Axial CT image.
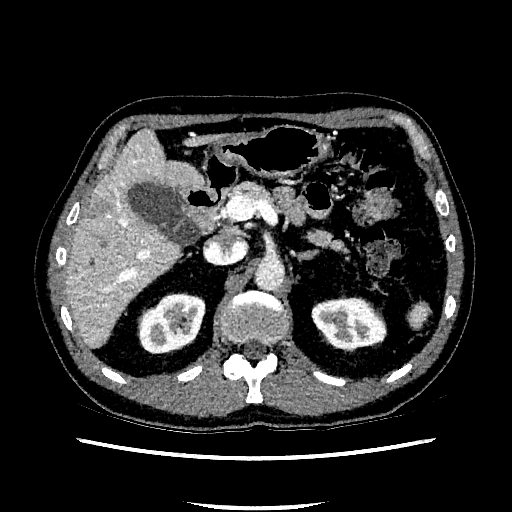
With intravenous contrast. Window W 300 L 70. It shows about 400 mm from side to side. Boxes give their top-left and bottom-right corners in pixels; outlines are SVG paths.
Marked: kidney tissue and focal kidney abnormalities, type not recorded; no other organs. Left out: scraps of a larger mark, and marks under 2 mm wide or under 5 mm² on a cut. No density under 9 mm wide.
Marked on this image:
The right renal parenchyma is at x1=138 y1=292 x2=207 y2=355; the slice crosses its upper pole. The left renal parenchyma is at x1=310 y1=296 x2=389 y2=352, cut through its upper pole.
No focal abnormality is marked in either kidney on this image.